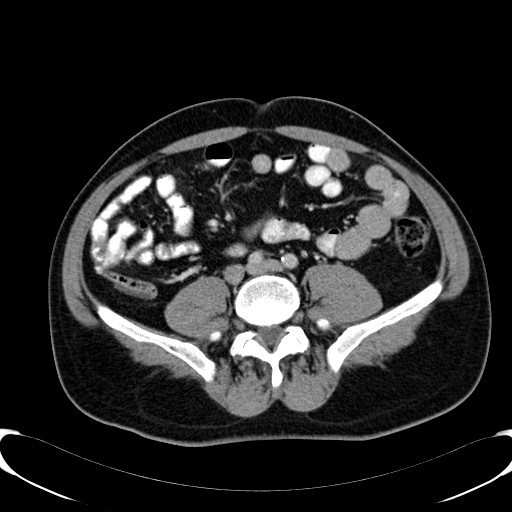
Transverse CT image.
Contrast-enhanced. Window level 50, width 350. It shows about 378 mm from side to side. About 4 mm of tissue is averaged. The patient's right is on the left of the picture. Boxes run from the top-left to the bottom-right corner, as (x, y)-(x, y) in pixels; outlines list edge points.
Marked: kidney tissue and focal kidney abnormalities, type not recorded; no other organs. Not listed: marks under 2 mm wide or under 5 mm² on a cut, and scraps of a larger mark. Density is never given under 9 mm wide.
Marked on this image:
No kidney is on this slice, which lies less than 3 cm below the level of the kidney.